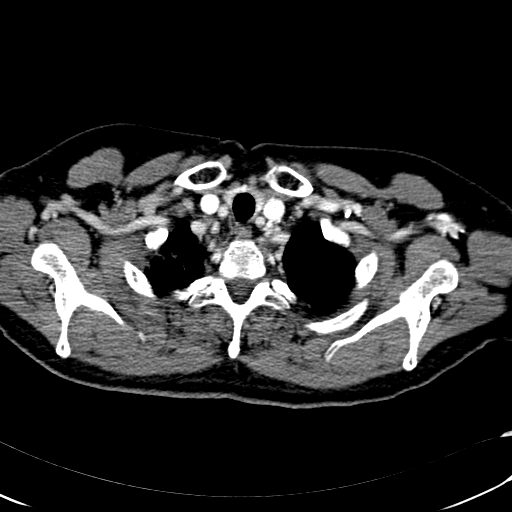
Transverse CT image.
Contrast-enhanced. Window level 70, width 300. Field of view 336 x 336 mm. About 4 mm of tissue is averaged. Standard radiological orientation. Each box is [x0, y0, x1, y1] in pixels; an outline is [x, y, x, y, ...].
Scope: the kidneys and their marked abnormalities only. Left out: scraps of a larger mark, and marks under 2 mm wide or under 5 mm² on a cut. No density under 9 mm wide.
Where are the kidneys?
This slice is about 25 cm above the level of the kidneys and shows no kidney.
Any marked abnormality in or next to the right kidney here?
No.
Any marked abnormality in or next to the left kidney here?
No.